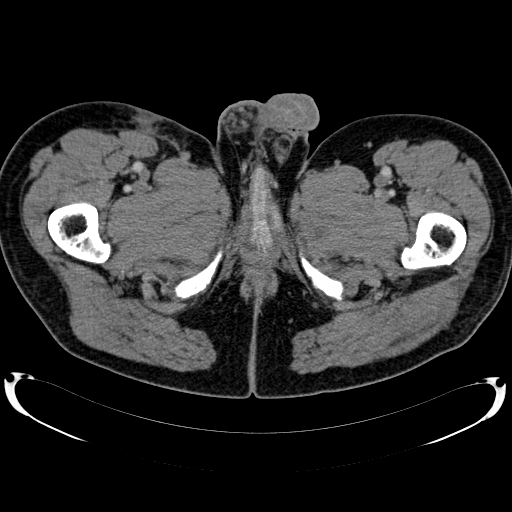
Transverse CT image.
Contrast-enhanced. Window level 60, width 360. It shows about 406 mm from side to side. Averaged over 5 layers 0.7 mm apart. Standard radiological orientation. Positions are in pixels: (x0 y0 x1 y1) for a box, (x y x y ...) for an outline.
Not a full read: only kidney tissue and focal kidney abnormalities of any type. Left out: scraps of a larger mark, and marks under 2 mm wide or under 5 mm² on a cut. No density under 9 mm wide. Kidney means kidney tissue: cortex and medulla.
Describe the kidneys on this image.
This slice is about 26 cm below the level of the kidneys and shows no kidney.